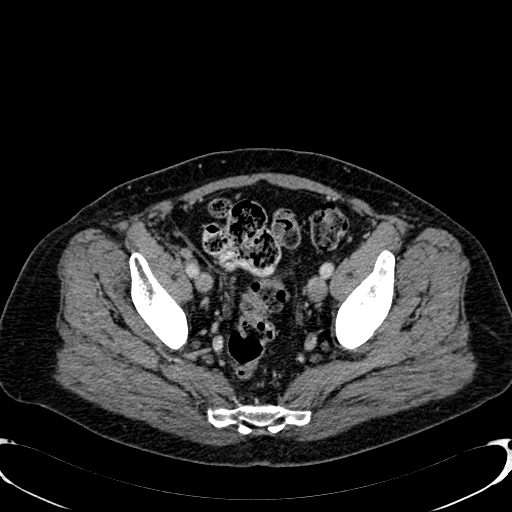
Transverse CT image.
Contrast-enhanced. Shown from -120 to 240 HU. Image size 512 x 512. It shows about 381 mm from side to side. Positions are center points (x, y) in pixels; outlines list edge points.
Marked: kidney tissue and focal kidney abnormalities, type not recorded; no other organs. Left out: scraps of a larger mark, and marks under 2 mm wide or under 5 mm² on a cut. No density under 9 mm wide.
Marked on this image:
This slice is roughly 13 cm below the level of the kidneys and shows no kidney.